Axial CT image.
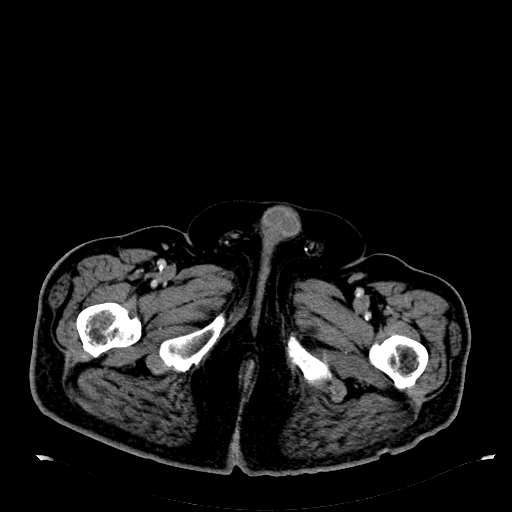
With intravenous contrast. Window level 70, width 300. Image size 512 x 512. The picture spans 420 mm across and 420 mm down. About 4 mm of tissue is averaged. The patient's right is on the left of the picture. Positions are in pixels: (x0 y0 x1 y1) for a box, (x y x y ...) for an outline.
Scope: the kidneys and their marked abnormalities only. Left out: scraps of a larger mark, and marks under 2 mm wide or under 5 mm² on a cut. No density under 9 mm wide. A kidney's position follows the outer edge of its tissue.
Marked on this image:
The slice lies below the level of the kidneys, by about 26 cm; no kidney tissue is cut.